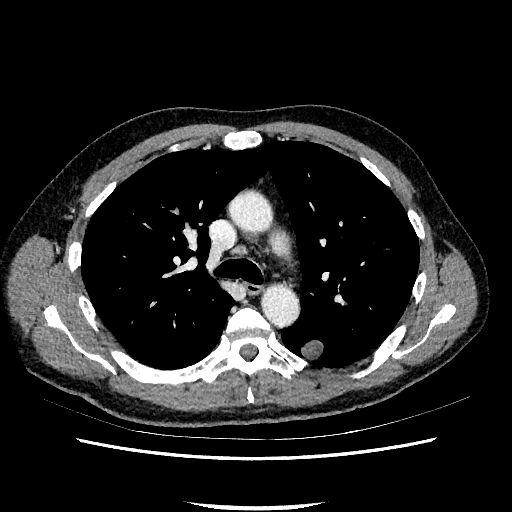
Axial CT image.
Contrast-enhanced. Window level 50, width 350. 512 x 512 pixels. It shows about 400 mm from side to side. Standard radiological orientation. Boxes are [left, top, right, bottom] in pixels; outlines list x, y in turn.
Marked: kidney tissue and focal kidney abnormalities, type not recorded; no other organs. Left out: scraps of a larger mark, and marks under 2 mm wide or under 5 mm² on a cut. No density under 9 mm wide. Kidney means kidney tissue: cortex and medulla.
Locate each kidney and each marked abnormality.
This slice is roughly 17 cm above the level of the kidneys and shows no kidney.